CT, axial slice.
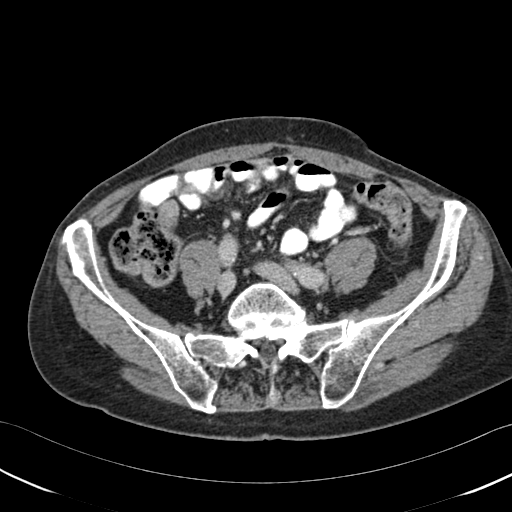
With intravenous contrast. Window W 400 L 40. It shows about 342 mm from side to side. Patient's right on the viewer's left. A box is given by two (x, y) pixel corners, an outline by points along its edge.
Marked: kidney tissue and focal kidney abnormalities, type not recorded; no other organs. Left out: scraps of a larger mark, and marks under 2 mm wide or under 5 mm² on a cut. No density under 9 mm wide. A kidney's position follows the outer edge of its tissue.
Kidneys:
The slice lies below the level of the kidneys, by roughly 4 cm; no kidney tissue is cut.